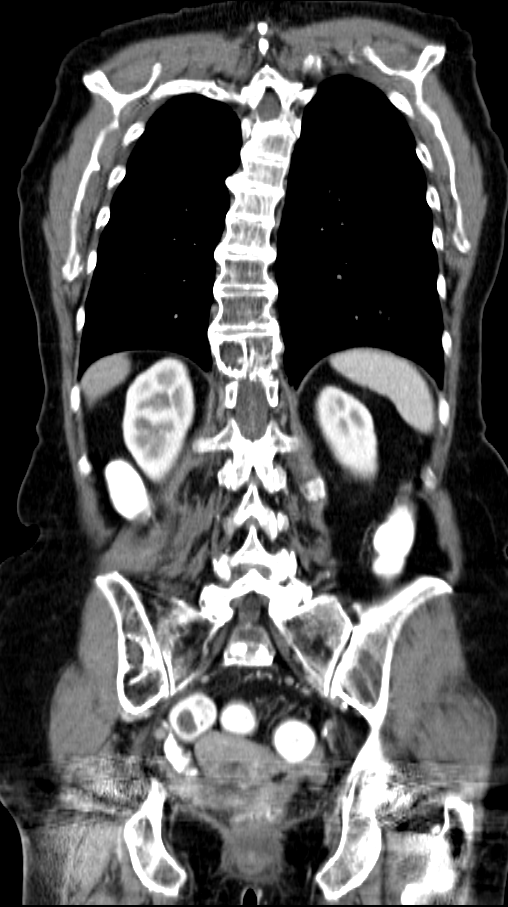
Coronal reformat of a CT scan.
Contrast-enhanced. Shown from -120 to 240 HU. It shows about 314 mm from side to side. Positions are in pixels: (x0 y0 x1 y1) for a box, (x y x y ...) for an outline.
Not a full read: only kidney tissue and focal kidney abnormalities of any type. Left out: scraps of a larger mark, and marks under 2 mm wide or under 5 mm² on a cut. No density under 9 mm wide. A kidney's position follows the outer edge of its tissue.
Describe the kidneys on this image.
Right kidney tissue: outline (167 358 173 358 177 360 182 363 186 368 193 390 194 412 191 424 179 454 165 475 160 479 153 479 147 476 146 473 142 470 130 454 130 451 123 437 122 422 126 410 126 398 130 387 144 372 146 372 157 362). Left kidney tissue: outline (326 387 337 387 341 391 346 392 350 396 359 401 369 412 374 425 374 433 376 437 377 446 377 463 375 471 372 476 362 476 344 466 339 461 329 445 318 420 317 411 318 399 322 391).
No abnormality is recorded in the left kidney on this cut.